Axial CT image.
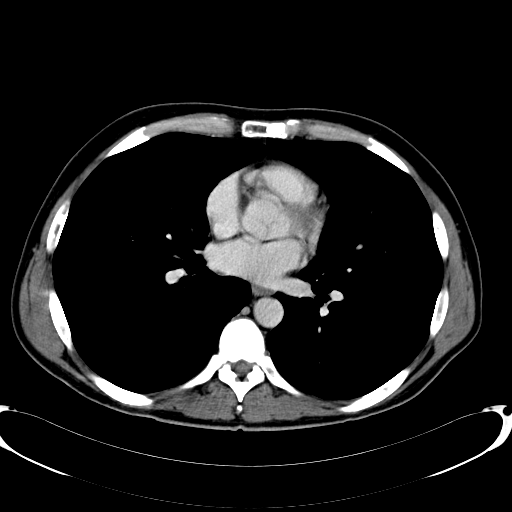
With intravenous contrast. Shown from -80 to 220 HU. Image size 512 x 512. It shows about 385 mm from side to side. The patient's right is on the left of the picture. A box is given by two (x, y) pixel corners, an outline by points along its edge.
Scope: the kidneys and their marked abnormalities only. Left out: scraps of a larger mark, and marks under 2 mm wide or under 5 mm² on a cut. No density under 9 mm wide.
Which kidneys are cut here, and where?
The slice lies above the level of the kidneys, by roughly 13 cm; no kidney tissue is cut.
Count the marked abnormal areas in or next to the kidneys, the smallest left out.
None.